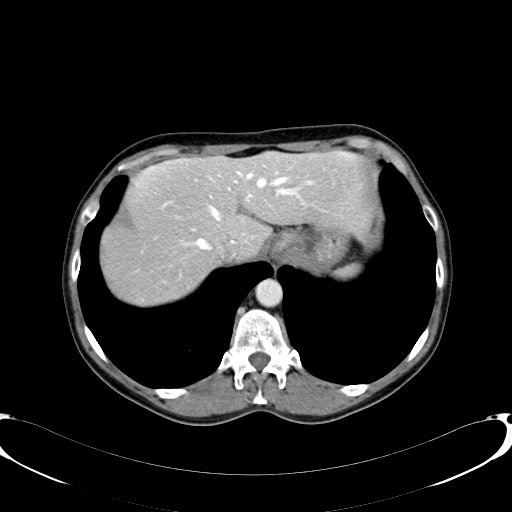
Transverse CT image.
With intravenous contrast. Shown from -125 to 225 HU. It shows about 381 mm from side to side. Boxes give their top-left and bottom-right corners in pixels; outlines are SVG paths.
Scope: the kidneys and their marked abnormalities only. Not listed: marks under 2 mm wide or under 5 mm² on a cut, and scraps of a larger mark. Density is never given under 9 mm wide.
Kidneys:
No kidney is on this slice, which lies less than 3 cm above the level of the kidneys.